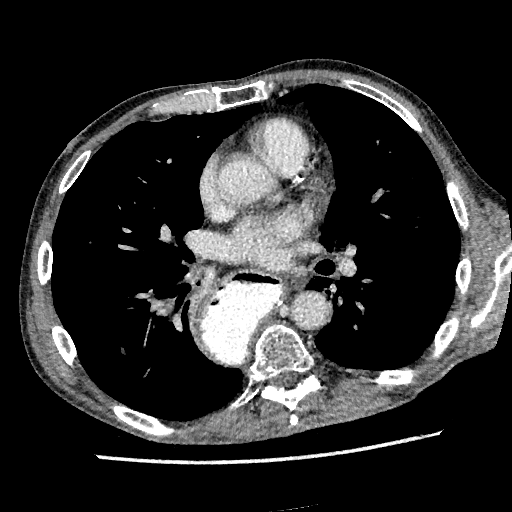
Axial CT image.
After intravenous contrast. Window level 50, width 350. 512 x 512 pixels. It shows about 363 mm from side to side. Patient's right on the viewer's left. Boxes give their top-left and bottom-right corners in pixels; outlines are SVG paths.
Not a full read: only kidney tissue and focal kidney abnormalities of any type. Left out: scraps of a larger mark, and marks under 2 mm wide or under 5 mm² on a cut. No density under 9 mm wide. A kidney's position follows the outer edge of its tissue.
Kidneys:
This slice is about 8 cm above the level of the kidneys and shows no kidney.